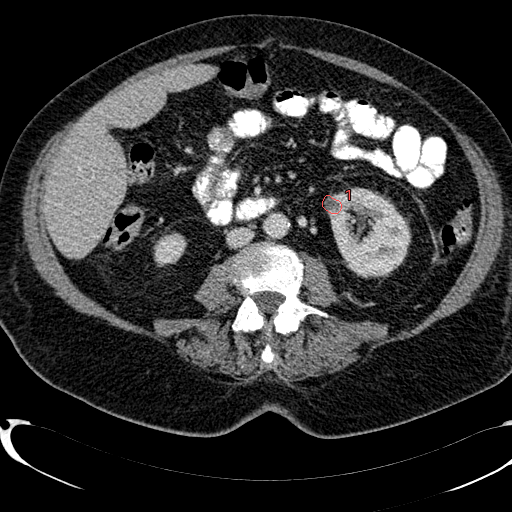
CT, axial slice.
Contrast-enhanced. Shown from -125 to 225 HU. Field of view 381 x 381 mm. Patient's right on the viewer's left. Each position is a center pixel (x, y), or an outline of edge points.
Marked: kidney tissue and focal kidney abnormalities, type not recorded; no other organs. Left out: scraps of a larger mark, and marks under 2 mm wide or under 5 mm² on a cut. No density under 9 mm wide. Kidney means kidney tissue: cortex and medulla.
Right kidney tissue: outline (172, 232) (179, 232) (180, 234) (183, 235) (187, 239) (187, 247) (185, 248) (184, 254) (181, 256) (179, 261) (176, 263) (173, 263) (172, 265) (159, 267) (157, 266) (155, 261) (156, 243) (160, 240) (161, 237) (163, 237) (164, 235) (167, 234) (171, 234); the slice crosses its lower pole. Left kidney tissue: outline (352, 188) (368, 189) (369, 191) (382, 196) (396, 208) (396, 210) (403, 216) (406, 222) (409, 224) (411, 231) (411, 243) (406, 258) (404, 259) (402, 265) (398, 269) (396, 269) (388, 275) (384, 275) (383, 277) (364, 278) (353, 273) (349, 269) (347, 264) (344, 262) (343, 256) (341, 255) (339, 247) (337, 246) (335, 235) (333, 234) (332, 230) (331, 219) (329, 218) (328, 211) (337, 212) (340, 208) (340, 205) (338, 202) (332, 200) (330, 196) (340, 194) (341, 192).
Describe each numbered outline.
1. Focal abnormality of the left kidney, anteromedial part, 14 x 10 mm, attenuation near 30 HU, hypodense to the adjacent parenchyma (110 HU).